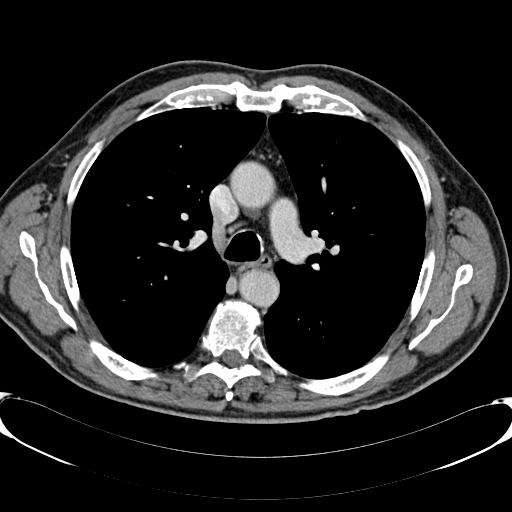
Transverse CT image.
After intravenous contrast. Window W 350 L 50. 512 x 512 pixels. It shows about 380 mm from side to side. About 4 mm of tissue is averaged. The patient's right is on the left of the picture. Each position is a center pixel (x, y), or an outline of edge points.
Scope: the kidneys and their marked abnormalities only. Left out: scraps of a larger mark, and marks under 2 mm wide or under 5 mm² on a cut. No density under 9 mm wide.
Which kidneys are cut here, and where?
The slice lies above the level of the kidneys, by about 18 cm; no kidney tissue is cut.
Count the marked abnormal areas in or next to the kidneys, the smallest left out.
None.